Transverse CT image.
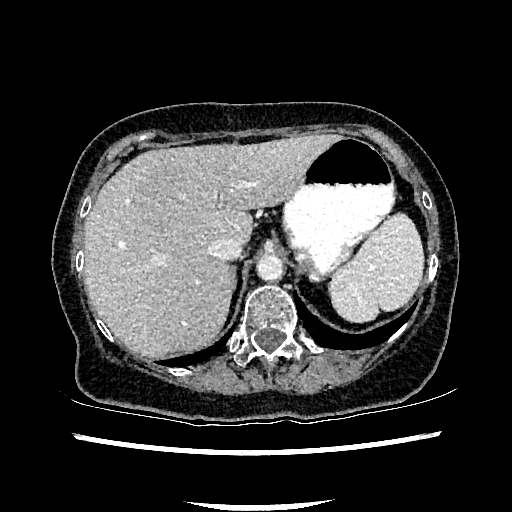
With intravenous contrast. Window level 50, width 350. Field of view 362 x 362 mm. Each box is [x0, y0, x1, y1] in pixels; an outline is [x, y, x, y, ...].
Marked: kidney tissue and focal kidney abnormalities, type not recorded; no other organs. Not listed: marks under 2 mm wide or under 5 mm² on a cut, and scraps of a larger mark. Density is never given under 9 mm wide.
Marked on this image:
This slice is less than 3 cm above the level of the kidneys and shows no kidney.